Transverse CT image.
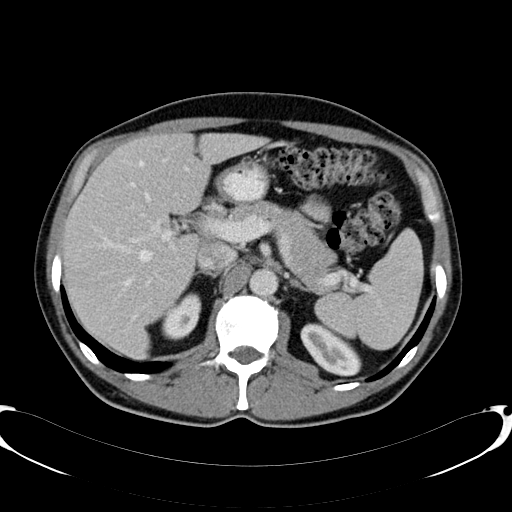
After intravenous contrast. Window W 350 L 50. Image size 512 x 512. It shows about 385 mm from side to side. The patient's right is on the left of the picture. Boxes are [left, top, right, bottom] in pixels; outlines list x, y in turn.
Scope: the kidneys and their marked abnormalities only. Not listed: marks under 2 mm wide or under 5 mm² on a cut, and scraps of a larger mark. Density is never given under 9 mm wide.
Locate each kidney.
Right kidney tissue: outline [188, 294, 195, 295, 200, 300, 199, 319, 194, 329, 187, 336, 178, 340, 171, 339, 164, 330, 165, 319, 173, 309, 182, 303, 182, 300]; the slice crosses its upper pole. Left kidney tissue: outline [312, 323, 328, 328, 345, 340, 361, 358, 361, 368, 356, 375, 339, 376, 325, 370, 326, 369, 324, 367, 321, 367, 322, 366, 314, 359, 309, 353, 309, 351, 306, 349, 300, 338, 302, 329], at the level of its upper pole.
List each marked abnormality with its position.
No abnormality is recorded in either kidney on this cut.